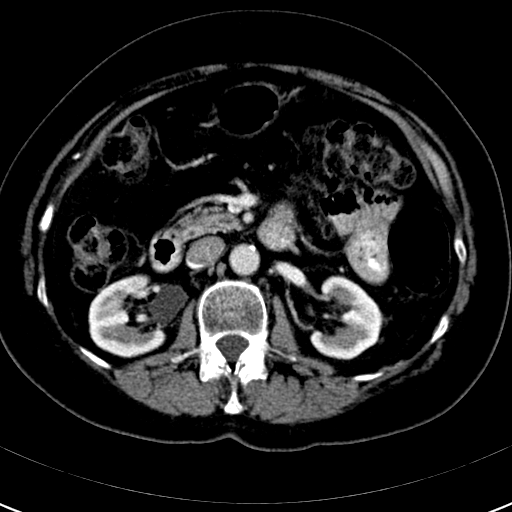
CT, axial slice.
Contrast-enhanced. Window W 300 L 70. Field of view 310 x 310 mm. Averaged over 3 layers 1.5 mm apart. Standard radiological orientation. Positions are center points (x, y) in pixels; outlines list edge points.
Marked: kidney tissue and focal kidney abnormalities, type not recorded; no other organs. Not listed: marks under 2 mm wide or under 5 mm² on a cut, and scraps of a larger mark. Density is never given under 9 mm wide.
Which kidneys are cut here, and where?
Right kidney tissue: outline (133, 276) (149, 277) (149, 283) (145, 287) (134, 291) (125, 300) (123, 309) (128, 314) (126, 322) (127, 324) (135, 330) (148, 334) (161, 331) (166, 340) (160, 346) (140, 356) (116, 356) (120, 355) (112, 354) (114, 353) (97, 345) (95, 341) (92, 339) (91, 330) (89, 329) (89, 307) (91, 305) (91, 302) (93, 303) (97, 297) (110, 285); the slice crosses its mid portion. Left kidney tissue: outline (333, 276) (344, 277) (363, 289) (366, 294) (374, 300) (375, 306) (376, 307) (379, 305) (379, 310) (382, 316) (382, 329) (381, 326) (378, 335) (378, 341) (368, 346) (366, 350) (359, 354) (360, 355) (357, 355) (355, 358) (352, 359) (331, 358) (329, 355) (322, 353) (312, 344) (310, 337) (313, 332) (322, 332) (325, 335) (330, 337) (331, 334) (333, 334) (336, 330) (343, 327) (343, 324) (340, 320) (343, 317) (343, 309) (340, 306) (339, 300) (332, 295) (326, 294) (323, 289) (324, 284) (329, 278); the slice crosses its mid portion.
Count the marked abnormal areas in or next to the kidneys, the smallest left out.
None.
No focal abnormality is marked in either kidney on this image.